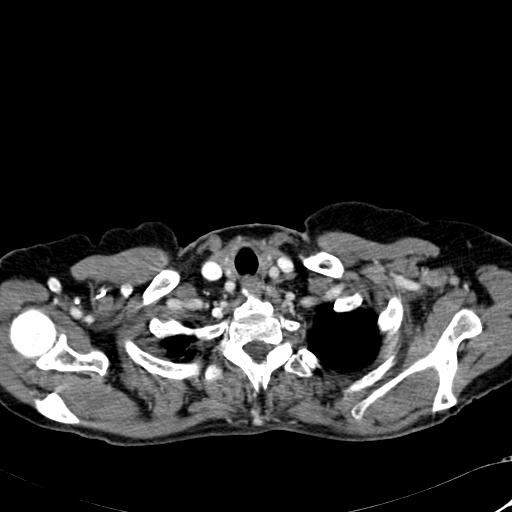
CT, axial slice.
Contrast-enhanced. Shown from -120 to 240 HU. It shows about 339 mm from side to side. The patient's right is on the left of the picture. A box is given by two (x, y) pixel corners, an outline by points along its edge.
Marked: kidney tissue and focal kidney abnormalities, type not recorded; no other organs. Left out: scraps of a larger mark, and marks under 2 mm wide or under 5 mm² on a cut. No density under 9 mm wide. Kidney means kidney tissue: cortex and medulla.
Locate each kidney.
The slice lies above the level of the kidney, by roughly 26 cm; no kidney tissue is cut.
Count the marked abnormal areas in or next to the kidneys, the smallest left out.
None.